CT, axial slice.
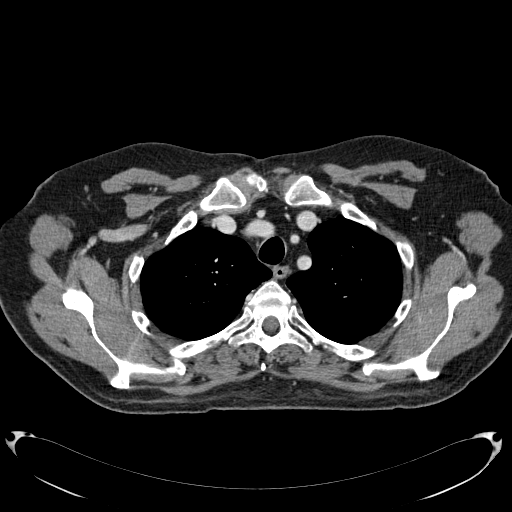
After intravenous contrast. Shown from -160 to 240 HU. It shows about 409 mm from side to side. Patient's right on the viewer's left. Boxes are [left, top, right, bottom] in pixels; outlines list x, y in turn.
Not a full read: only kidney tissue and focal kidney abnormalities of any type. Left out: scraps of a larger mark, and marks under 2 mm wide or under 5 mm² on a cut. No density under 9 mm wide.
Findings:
This slice is about 21 cm above the level of the kidneys and shows no kidney.